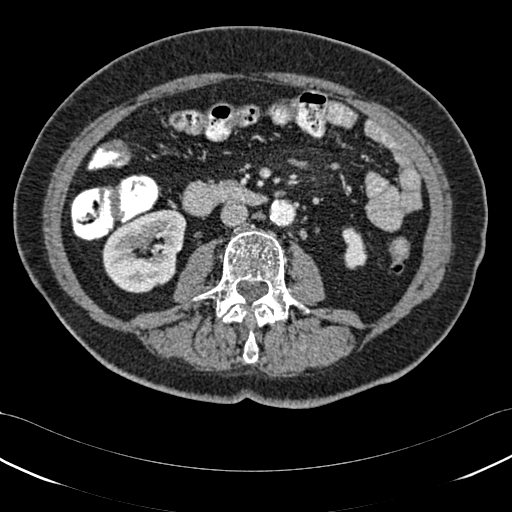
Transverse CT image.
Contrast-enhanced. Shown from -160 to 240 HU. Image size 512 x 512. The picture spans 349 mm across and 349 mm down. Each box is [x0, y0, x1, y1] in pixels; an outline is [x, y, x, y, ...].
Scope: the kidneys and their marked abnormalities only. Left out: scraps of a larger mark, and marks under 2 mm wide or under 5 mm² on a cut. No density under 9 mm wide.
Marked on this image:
The right renal parenchyma is at [101, 208, 188, 294]. The left renal parenchyma is at [340, 224, 369, 270].
No focal abnormality is recorded in either kidney on this cut.